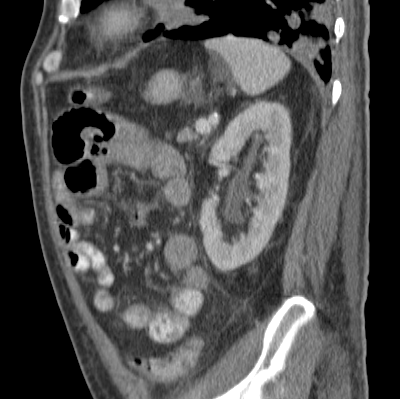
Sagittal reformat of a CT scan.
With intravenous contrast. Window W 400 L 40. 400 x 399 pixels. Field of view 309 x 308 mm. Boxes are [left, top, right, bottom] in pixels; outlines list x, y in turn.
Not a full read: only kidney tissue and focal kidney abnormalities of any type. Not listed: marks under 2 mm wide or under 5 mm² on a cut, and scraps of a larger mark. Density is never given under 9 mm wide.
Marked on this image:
Left kidney [198, 99, 294, 273].
No abnormality is recorded in the left kidney on this cut.